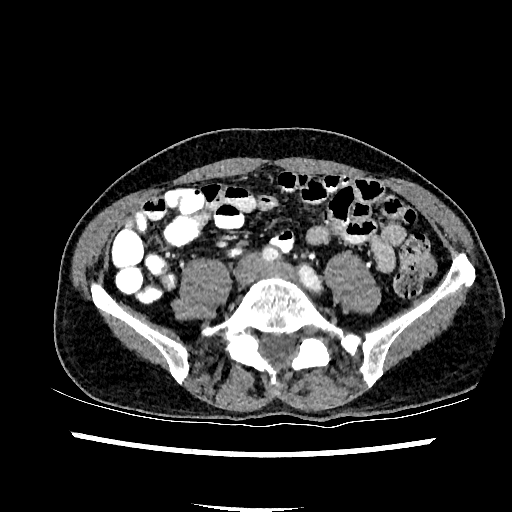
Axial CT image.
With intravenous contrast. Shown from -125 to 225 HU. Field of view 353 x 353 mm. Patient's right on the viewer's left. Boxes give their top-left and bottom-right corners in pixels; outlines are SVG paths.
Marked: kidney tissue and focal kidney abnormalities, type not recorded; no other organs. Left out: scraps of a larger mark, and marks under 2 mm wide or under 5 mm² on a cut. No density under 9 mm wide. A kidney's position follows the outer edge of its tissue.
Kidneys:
The slice lies below the level of the kidneys, by roughly 6 cm; no kidney tissue is cut.